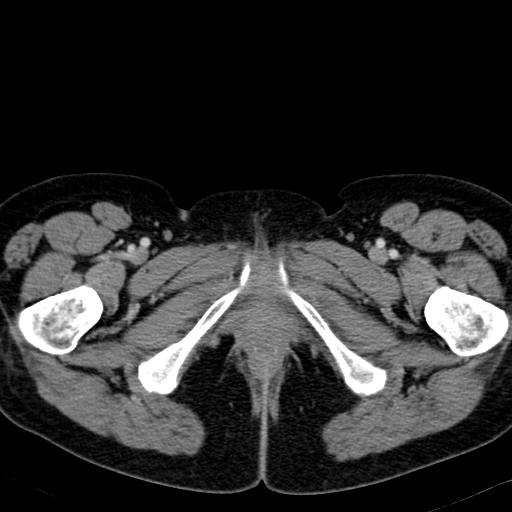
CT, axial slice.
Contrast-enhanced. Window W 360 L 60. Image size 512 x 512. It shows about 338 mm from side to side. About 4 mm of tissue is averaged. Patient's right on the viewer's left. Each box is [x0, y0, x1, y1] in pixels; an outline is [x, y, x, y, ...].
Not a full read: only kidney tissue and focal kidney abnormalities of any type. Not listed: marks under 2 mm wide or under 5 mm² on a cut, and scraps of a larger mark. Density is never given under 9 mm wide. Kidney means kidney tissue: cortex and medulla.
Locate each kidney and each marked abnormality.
No kidney is on this slice, which lies about 21 cm below the level of the kidneys.